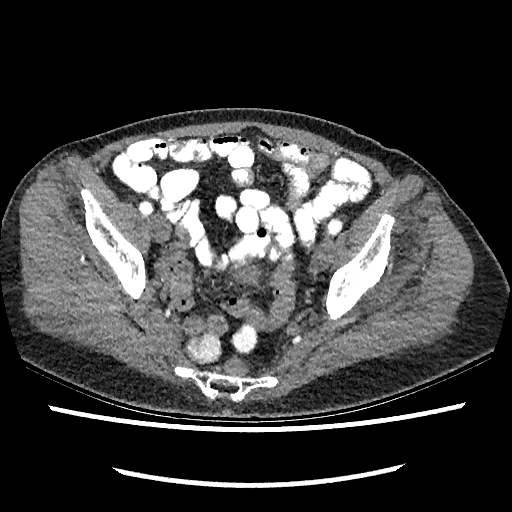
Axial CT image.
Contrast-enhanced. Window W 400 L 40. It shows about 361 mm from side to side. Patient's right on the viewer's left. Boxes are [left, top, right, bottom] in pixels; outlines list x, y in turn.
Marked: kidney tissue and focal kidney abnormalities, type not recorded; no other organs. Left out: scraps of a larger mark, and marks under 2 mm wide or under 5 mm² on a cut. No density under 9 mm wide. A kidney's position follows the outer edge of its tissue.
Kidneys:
No kidney is on this slice, which lies about 9 cm below the level of the kidneys.